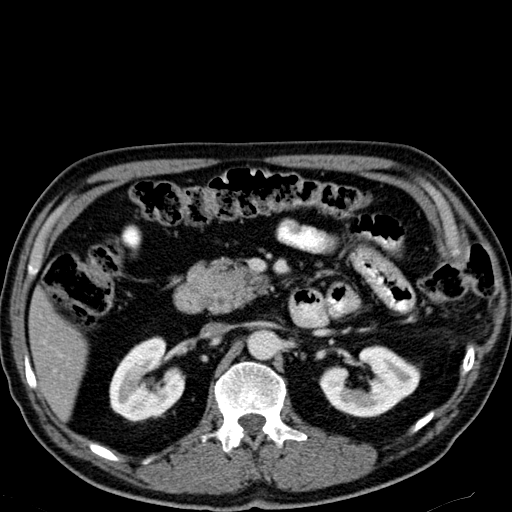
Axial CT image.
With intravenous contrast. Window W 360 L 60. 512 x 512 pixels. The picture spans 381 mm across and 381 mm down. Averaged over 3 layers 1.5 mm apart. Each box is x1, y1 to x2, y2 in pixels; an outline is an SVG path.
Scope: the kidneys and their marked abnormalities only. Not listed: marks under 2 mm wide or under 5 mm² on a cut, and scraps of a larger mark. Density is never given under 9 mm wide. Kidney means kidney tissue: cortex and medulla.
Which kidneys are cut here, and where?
Right kidney x1=108 y1=337 x2=187 y2=423. The left renal parenchyma is at x1=318 y1=345 x2=421 y2=419, cut through its interpolar region.
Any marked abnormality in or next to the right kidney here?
No. No abnormality is recorded in the right kidney on this cut.
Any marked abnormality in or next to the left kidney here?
No. The left kidney shows no marked abnormality here.